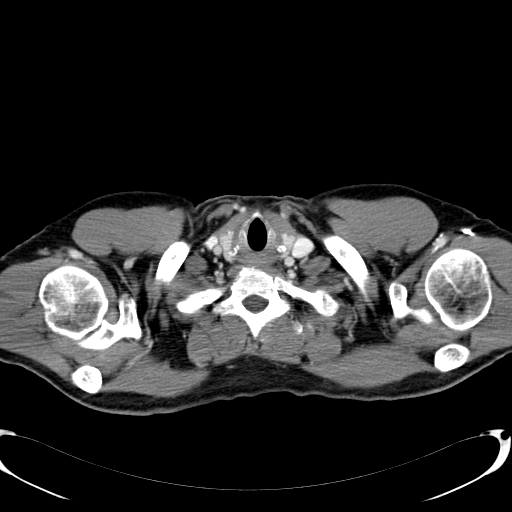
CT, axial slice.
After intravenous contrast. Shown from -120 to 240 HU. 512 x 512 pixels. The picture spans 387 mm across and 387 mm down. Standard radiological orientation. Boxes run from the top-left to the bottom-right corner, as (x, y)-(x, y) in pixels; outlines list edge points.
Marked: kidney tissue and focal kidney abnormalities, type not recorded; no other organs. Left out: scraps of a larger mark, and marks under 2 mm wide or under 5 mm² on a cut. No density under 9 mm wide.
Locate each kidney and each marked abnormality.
The slice lies above the level of the kidney, by roughly 25 cm; no kidney tissue is cut.